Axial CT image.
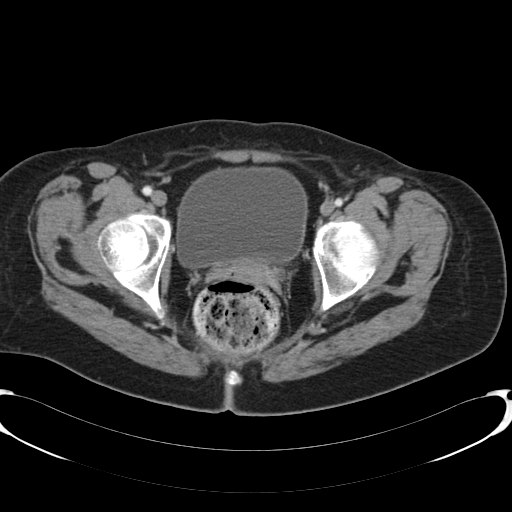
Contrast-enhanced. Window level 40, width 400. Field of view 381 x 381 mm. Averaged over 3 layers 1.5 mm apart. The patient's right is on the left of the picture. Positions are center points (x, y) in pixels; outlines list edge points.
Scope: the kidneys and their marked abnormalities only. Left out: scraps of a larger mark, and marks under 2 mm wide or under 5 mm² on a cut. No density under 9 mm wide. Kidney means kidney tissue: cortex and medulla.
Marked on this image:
No kidney is on this slice, which lies about 15 cm below the level of the kidneys.